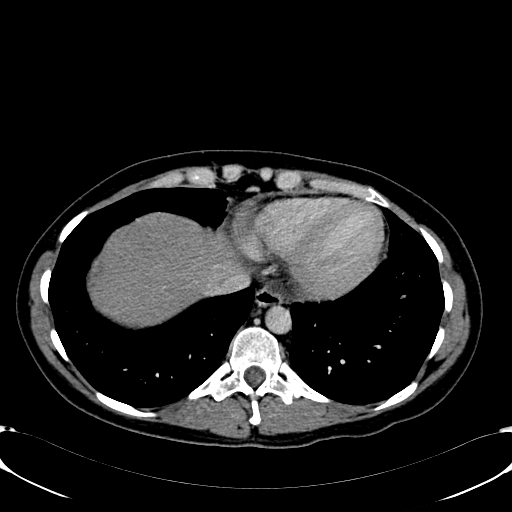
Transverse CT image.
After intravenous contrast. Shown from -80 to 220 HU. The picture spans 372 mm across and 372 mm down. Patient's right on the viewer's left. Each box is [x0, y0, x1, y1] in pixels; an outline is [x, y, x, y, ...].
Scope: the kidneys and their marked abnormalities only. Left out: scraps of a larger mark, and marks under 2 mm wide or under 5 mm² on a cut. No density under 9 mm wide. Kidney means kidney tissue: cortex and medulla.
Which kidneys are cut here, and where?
No kidney is on this slice, which lies about 3 cm above the level of the kidneys.
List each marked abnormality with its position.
None.